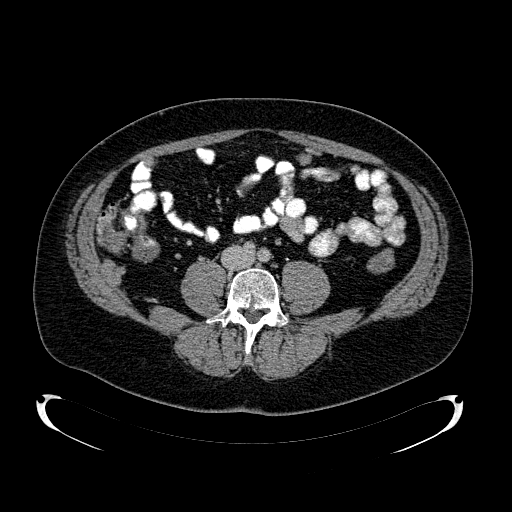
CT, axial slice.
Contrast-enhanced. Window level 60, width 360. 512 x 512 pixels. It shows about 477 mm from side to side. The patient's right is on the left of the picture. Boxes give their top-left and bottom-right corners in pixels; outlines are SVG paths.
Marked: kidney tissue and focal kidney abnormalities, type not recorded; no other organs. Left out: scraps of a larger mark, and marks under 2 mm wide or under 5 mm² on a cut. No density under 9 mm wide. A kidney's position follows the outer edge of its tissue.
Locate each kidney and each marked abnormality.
No kidney is on this slice, which lies roughly 4 cm below the level of the kidneys.